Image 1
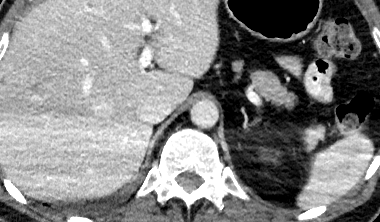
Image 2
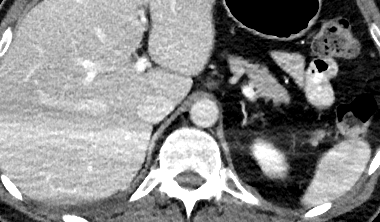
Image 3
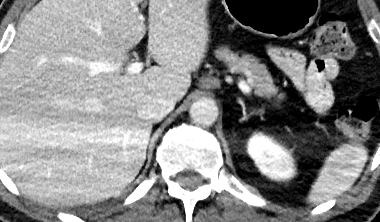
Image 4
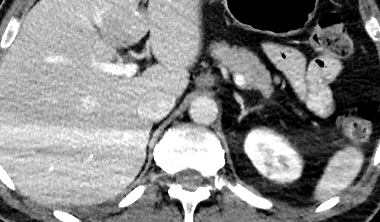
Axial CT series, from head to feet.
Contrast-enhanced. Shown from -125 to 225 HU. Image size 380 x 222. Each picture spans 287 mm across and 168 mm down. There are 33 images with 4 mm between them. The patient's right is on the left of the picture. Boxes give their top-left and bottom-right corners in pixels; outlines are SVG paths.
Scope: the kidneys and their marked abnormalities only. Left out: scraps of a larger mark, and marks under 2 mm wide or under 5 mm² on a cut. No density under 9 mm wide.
Left kidney: first seen on image 2. Image 3: left kidney x1=245 y1=133 x2=298 y2=182. No lesion is marked on images 1 to 4.
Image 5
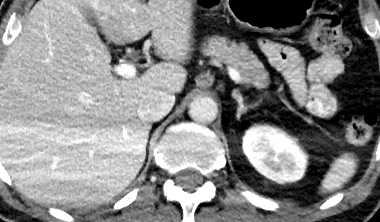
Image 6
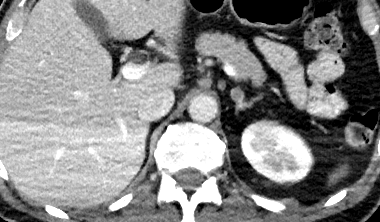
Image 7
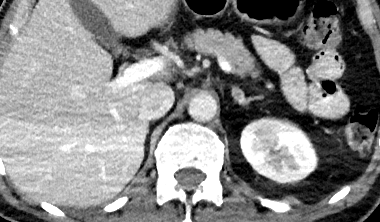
Image 7: left kidney x1=239 y1=116 x2=319 y2=185. No lesion is marked on images 5 to 7.
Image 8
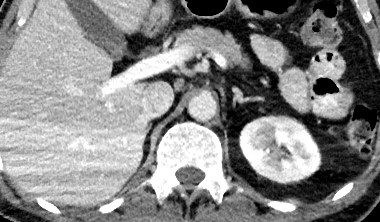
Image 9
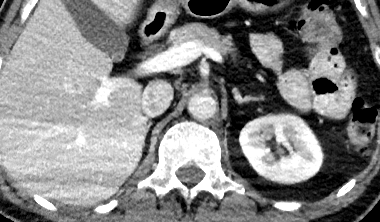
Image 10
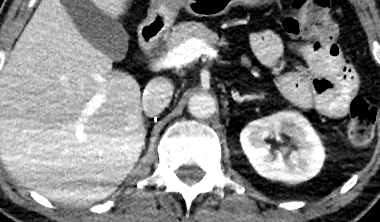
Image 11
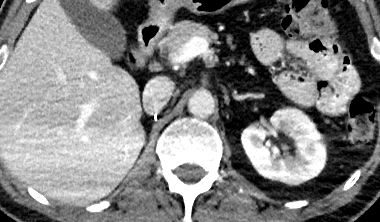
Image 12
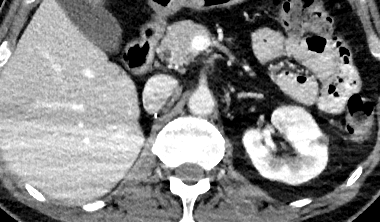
Image 10: left kidney x1=238 y1=109 x2=326 y2=186. The left kidney shows a lesion that goes on past image 12.
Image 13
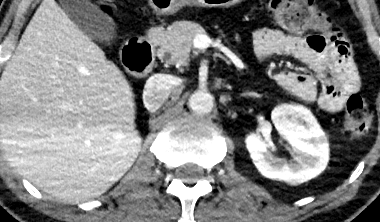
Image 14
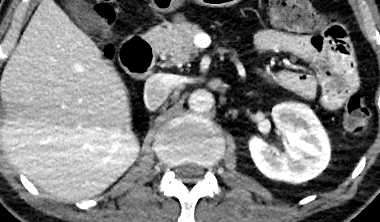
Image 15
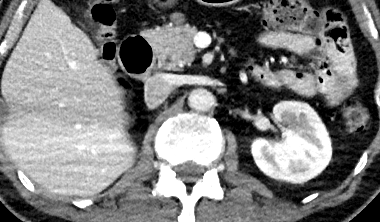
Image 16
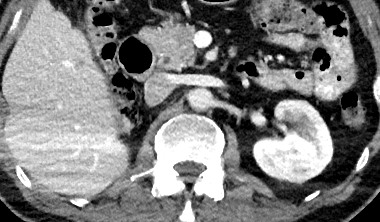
On image 13, left kidney outline M281 104H297L308 108L324 132L323 136L317 139L318 142L320 144L329 142V156L327 167L323 172L318 174L316 177L297 185H290V183L265 177L261 174L255 167L246 146L247 135L250 132H257L264 141L271 147L273 152L277 156L284 158H289L291 156L294 152V150L284 137L283 133L276 129L271 119L272 110L277 105Z. 1.0 x 1.0 cm lesion of the left kidney, lateral part, at the junction of the interpolar region and upper pole, seen from image 11 to 13; on image 12 it is at x1=315 y1=133 x2=330 y2=148; about 55 HU inside, hypodense to the adjacent parenchyma (230 HU).
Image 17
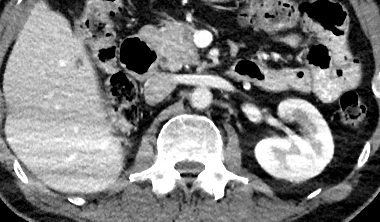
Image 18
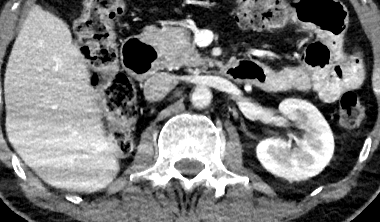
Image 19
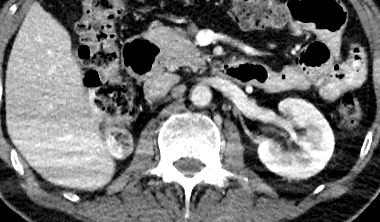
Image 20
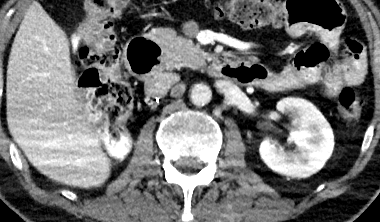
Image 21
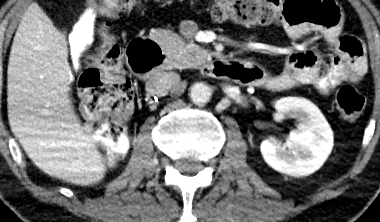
Image 20: left kidney x1=257 y1=94 x2=336 y2=179. Images 17 to 21: no lesion recorded.
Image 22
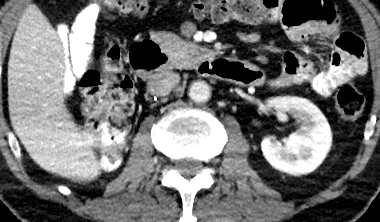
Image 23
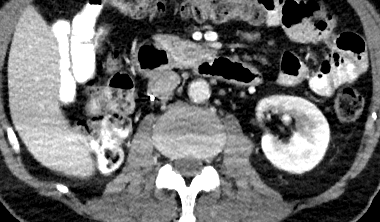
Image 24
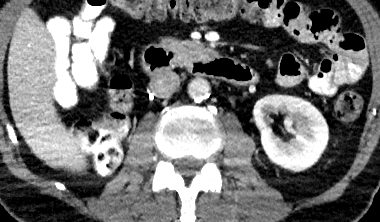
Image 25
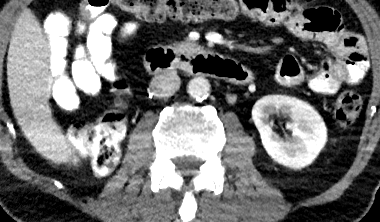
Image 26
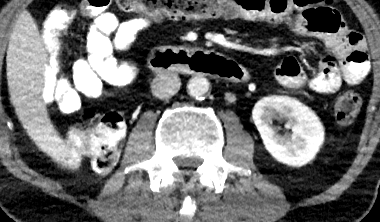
Image 23: left kidney x1=254 y1=93 x2=331 y2=175. Images 22 to 26: no lesion recorded.
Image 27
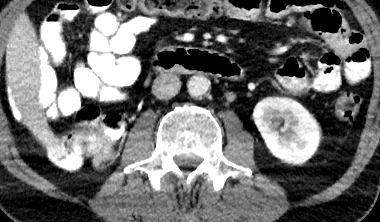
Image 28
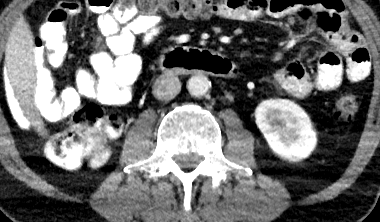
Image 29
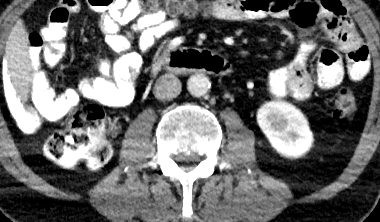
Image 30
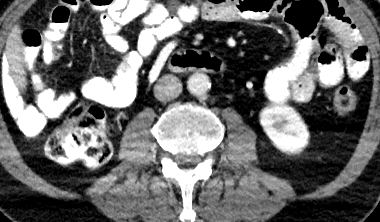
On image 30, left kidney x1=258 y1=102 x2=310 y2=154. Images 27 to 30: no lesion recorded.
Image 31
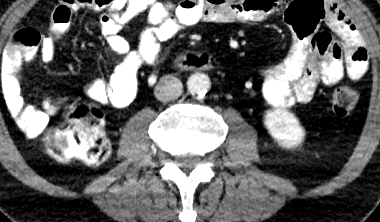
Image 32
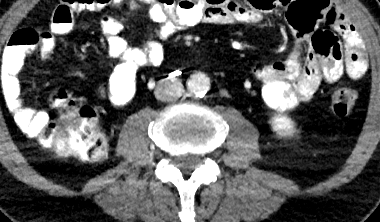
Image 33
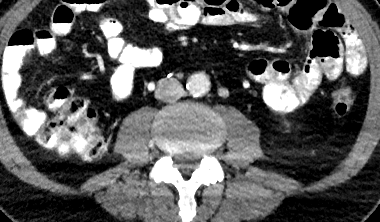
On image 32, left kidney x1=269 y1=112 x2=297 y2=138. No lesion is marked on images 31 to 33. The left kidney ends on image 32.
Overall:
There is no right kidney.
The left kidney measures about 13 cm from pole to pole (tissue volume about 230 mL), with one marked lesion.